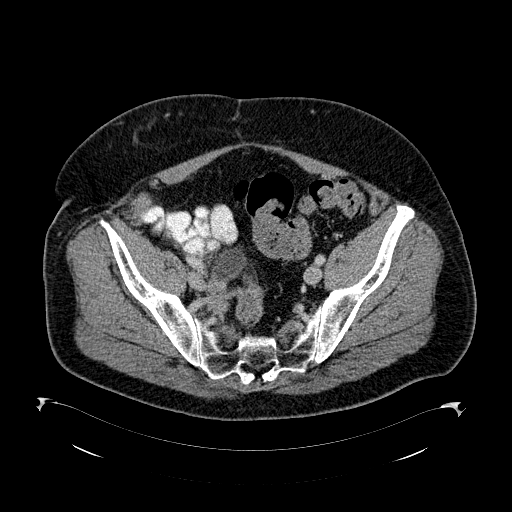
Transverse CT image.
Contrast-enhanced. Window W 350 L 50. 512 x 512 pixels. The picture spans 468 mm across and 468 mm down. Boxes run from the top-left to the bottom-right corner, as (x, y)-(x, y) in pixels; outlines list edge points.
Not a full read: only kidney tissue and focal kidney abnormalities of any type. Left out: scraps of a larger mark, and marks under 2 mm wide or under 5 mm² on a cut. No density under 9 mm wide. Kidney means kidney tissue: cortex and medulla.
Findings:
The slice lies below the level of the kidneys, by about 15 cm; no kidney tissue is cut.